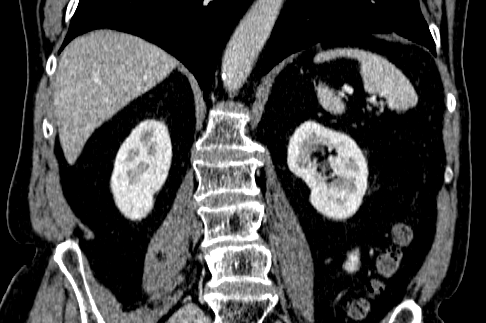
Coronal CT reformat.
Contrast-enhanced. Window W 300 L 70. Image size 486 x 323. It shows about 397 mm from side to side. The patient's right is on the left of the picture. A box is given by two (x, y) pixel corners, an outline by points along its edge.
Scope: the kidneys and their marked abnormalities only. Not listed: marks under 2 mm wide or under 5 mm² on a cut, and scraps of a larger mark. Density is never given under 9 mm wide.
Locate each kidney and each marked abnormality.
Right kidney tissue: (110, 117)-(173, 222). The left renal parenchyma is at (286, 117)-(370, 221).
No lesion is recorded in either kidney on this cut.